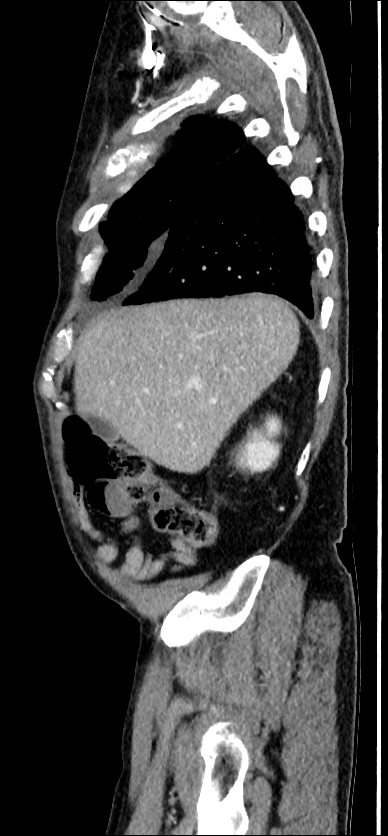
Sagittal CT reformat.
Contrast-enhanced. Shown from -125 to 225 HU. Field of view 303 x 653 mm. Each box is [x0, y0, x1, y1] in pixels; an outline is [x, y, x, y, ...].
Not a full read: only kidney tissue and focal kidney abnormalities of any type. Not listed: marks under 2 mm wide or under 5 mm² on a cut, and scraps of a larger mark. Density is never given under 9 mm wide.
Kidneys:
Right kidney [234, 414, 283, 473].